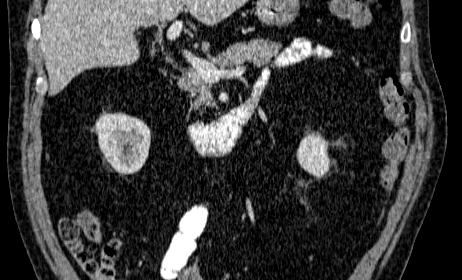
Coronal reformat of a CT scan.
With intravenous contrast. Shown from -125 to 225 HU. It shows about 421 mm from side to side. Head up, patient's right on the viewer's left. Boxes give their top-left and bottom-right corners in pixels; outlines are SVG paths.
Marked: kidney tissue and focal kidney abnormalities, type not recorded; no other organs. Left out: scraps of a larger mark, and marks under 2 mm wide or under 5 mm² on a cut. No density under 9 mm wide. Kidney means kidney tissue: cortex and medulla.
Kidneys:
Right kidney tissue: outline M108 114H129L144 122L150 130L151 140L148 158L140 170L133 175H121L115 171L104 155L100 145V141L96 133V121L102 115Z. Left kidney tissue: outline M310 135H317L320 137L326 142V145L328 147L329 157L331 159L326 176H313L307 173L299 165L297 161L298 157L297 148Z.
The right kidney has a focal lesion of 10 by 8 mm, at x1=121 y1=146 x2=134 y2=157.
The left kidney shows no marked focal lesion here.